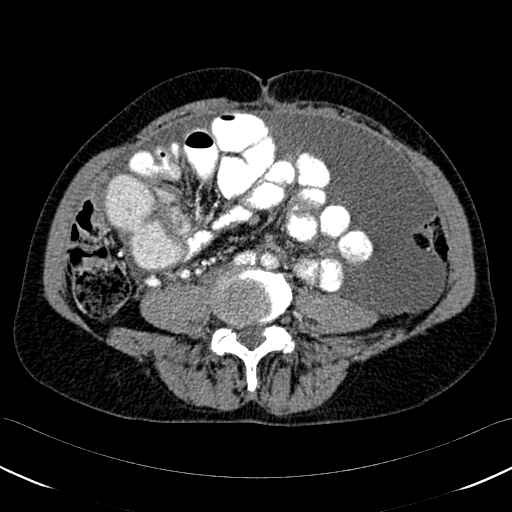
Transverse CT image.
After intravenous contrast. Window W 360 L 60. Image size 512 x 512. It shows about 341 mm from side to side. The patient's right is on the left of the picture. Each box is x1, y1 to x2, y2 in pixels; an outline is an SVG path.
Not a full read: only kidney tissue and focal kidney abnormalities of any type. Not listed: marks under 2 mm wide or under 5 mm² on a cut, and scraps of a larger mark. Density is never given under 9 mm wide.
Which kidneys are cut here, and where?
This slice is about 4 cm below the level of the kidneys and shows no kidney.
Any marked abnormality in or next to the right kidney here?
No.
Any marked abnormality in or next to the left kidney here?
No.